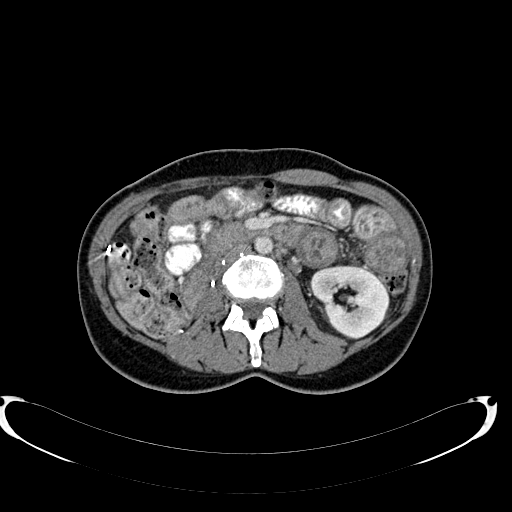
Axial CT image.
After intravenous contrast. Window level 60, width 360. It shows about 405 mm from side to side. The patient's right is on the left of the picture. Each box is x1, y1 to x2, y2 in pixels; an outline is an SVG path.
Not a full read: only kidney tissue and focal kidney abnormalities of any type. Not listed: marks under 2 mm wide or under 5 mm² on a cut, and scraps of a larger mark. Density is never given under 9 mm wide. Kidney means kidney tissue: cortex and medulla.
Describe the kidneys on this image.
The right renal fossa holds no kidney. Left kidney tissue: outline M346 266L356 267L373 274L381 282L387 291L389 297L388 307L381 322L371 332L360 337H352L345 334L337 330L331 324L325 302L316 296L312 290L311 285L312 278L317 272L329 268H338Z.
No focal abnormality is marked in the left kidney on this image.